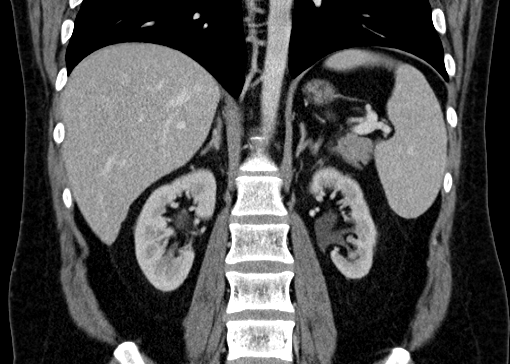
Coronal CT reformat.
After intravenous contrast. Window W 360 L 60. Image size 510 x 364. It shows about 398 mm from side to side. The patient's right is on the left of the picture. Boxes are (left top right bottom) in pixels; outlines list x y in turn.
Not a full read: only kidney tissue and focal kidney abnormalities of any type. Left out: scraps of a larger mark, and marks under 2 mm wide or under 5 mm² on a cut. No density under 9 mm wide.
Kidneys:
Right kidney tissue: outline (199 170 208 170 212 173 215 179 215 206 212 214 208 218 202 218 197 213 198 206 194 199 184 192 166 207 165 212 163 214 164 226 160 233 162 236 161 241 166 245 165 252 167 254 173 253 176 256 180 252 180 250 189 244 194 255 193 263 191 265 189 272 181 285 176 290 162 291 157 289 148 280 141 269 138 259 136 257 136 224 138 222 140 213 146 201 155 190 163 185 170 184 182 176). Left kidney tissue: outline (321 169 335 169 343 175 353 179 358 184 362 190 365 202 368 206 369 213 377 230 376 243 373 249 372 265 368 274 361 279 346 278 337 269 336 265 332 260 331 252 334 250 339 250 339 253 342 256 346 258 348 257 356 247 354 240 357 235 354 231 355 227 350 207 348 203 344 201 339 192 335 192 331 189 326 189 324 191 319 191 314 194 310 190 314 174).
No lesion is recorded in either kidney on this cut.